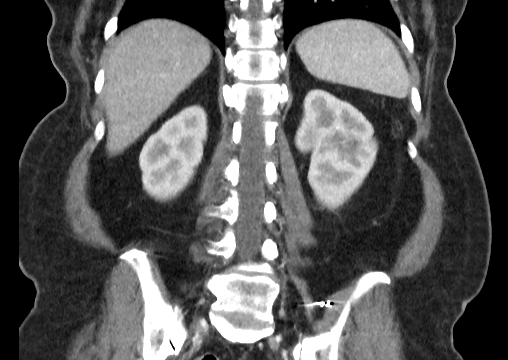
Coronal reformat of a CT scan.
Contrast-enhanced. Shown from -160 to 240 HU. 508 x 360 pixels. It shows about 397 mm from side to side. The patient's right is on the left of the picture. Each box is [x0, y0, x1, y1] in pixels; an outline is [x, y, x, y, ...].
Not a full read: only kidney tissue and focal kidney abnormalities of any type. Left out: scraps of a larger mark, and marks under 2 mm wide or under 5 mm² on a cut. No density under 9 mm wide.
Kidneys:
The right renal parenchyma is at [137, 103, 209, 201]. Left kidney [295, 87, 380, 210].
No abnormality is recorded in either kidney on this cut.